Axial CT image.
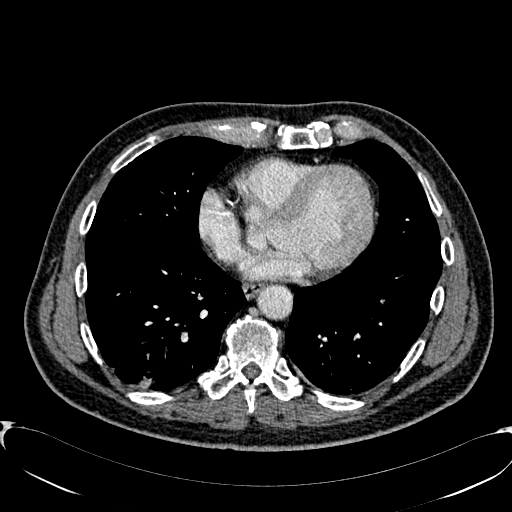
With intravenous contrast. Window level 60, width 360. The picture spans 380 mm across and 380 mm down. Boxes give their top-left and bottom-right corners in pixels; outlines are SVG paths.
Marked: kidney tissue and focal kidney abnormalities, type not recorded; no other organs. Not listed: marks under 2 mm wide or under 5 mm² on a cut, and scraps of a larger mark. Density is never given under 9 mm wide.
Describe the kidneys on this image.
The slice lies above the level of the kidney, by roughly 9 cm; no kidney tissue is cut.